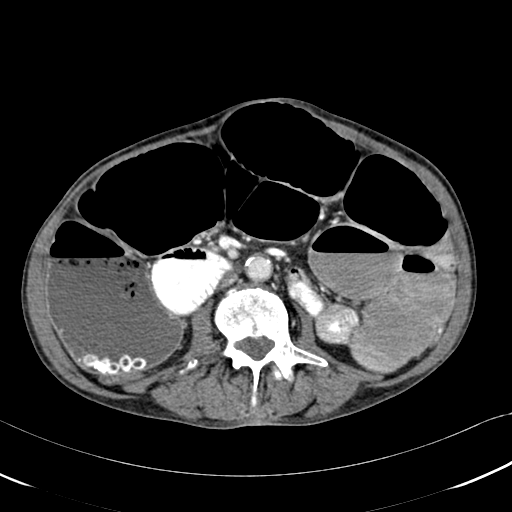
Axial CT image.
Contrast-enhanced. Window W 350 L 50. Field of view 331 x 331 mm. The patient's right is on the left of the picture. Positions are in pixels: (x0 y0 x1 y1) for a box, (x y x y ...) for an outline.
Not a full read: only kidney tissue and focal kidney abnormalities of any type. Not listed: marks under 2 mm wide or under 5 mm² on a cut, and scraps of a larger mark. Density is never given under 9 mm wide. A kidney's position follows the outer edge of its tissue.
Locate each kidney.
This slice is less than 3 cm below the level of the kidneys and shows no kidney.
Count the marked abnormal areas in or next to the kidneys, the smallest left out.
None.